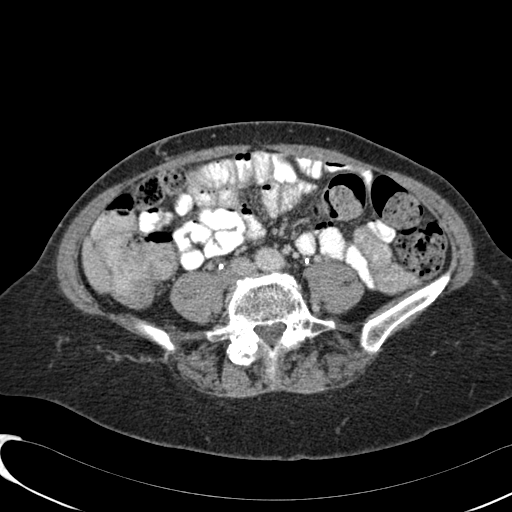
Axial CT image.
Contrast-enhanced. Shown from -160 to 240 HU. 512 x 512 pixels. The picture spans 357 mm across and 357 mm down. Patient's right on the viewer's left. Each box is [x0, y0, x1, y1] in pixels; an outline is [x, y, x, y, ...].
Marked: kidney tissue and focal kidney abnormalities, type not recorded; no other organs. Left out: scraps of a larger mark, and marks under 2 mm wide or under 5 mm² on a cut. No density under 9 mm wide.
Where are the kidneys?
This slice is about 3 cm below the level of the kidneys and shows no kidney.
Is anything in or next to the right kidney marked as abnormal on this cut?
No.
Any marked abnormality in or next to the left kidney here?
No.